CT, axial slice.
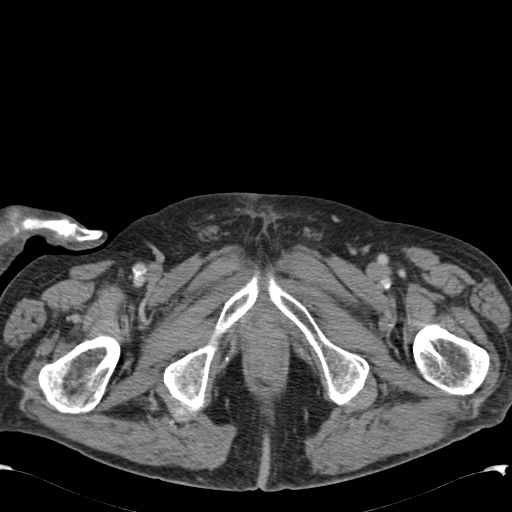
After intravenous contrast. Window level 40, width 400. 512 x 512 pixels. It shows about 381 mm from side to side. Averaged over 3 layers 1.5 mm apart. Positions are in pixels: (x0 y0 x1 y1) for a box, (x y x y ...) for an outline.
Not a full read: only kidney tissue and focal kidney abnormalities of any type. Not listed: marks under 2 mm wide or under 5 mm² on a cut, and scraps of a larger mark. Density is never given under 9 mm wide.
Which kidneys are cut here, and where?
This slice is roughly 23 cm below the level of the kidneys and shows no kidney.
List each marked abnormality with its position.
None.